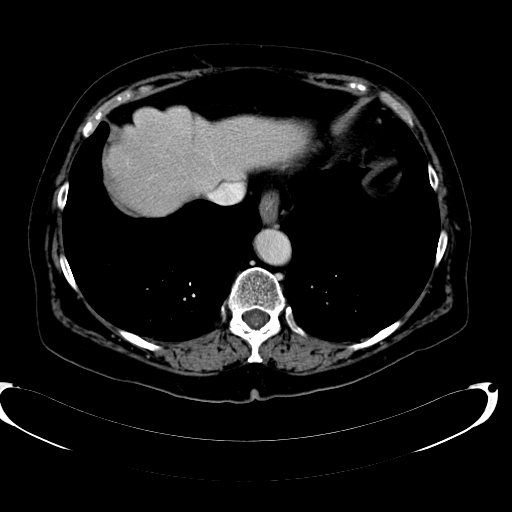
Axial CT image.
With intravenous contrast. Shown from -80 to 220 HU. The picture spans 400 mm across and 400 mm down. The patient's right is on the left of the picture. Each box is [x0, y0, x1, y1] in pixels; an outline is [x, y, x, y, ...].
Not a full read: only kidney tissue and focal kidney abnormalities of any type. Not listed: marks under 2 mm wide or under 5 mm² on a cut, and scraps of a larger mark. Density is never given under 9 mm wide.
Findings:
This slice is roughly 6 cm above the level of the kidneys and shows no kidney.